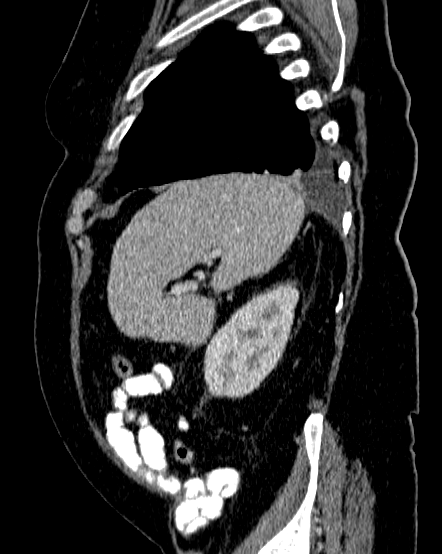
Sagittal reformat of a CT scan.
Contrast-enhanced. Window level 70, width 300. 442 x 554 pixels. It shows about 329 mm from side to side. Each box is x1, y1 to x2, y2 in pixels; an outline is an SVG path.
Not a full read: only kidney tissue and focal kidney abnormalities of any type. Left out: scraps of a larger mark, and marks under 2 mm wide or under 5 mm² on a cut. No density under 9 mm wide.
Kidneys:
Left kidney x1=202 y1=282 x2=301 y2=401.
No abnormality is recorded in the left kidney on this cut.